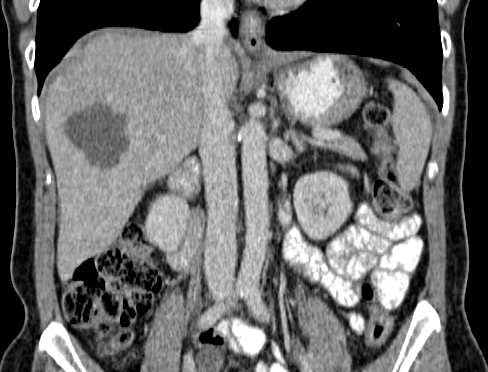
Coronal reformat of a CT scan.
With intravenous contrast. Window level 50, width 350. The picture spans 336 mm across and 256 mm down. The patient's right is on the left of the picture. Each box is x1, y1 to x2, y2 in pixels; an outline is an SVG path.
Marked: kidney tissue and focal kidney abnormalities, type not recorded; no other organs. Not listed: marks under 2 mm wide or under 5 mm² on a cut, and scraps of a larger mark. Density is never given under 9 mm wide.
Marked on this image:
Right kidney x1=145 y1=196 x2=190 y2=252. Left kidney x1=292 y1=170 x2=353 y2=243.
No focal abnormality is marked in either kidney on this image.